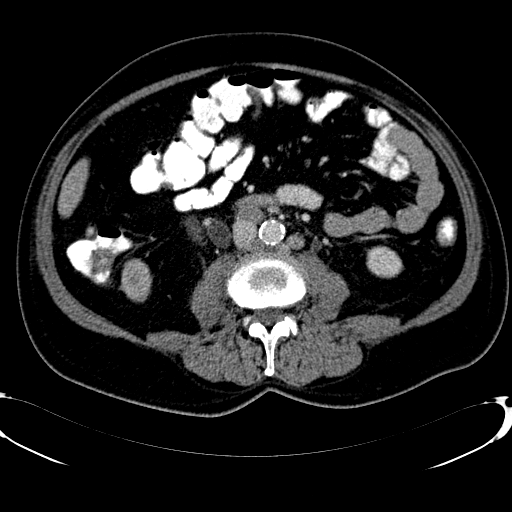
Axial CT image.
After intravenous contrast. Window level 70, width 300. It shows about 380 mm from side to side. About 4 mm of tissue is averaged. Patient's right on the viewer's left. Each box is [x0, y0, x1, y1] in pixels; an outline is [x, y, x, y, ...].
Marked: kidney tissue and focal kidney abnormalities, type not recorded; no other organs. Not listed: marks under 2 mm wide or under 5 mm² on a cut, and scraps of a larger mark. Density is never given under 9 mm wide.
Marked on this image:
The right renal parenchyma is at [121, 258, 153, 302], at the level of its lower third. Left kidney tissue: [364, 245, 405, 280]; the slice crosses its lower third.
No lesion is recorded in either kidney on this cut.